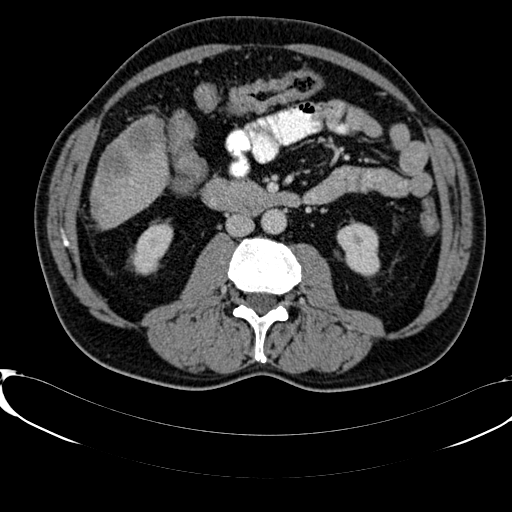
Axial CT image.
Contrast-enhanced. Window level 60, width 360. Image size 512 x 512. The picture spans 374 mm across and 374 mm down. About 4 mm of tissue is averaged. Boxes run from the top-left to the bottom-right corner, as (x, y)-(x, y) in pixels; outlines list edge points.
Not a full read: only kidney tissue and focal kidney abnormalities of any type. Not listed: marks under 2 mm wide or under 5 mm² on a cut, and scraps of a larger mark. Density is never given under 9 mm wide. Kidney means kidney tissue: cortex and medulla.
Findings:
Right kidney tissue: outline (160, 223) (167, 223) (172, 227) (172, 232) (174, 235) (172, 236) (171, 244) (168, 247) (167, 252) (160, 260) (159, 267) (157, 268) (157, 270) (155, 272) (152, 272) (151, 274) (141, 274) (136, 270) (136, 267) (134, 266) (134, 253) (136, 252) (137, 242) (140, 239) (141, 235) (149, 227) (152, 225) (159, 225), cut through its lower pole. Left kidney tissue: outline (352, 223) (363, 223) (364, 225) (371, 227) (375, 231) (376, 237) (378, 238) (378, 256) (379, 260) (381, 261) (381, 267) (379, 268) (379, 271) (376, 274) (372, 275) (371, 277) (361, 275) (358, 272) (353, 271) (348, 266) (345, 260) (344, 250) (338, 244) (338, 231) (342, 227) (351, 225), cut through its lower pole.
No lesion is recorded in either kidney on this cut.